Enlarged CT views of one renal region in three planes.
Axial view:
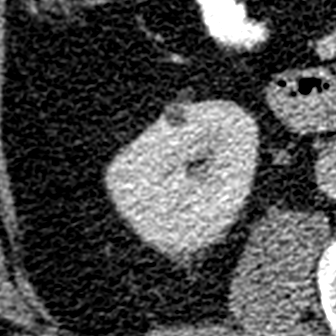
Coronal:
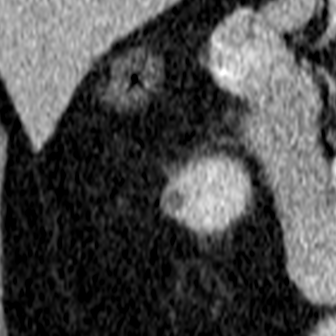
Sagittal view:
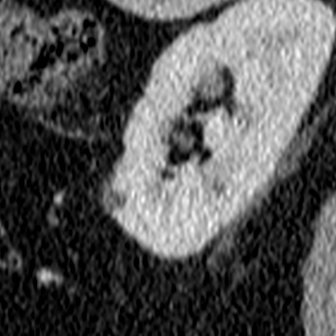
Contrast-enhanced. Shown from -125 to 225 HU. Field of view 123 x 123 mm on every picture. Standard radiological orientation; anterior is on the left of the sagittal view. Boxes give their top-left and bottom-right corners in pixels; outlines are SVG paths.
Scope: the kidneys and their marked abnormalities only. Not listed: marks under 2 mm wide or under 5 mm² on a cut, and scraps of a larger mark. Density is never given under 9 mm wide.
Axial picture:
Right kidney tissue: outline M201 101H233V103L252 120L257 130V160L255 162L253 182L250 189L246 191L245 199L238 208V213L233 220L222 229L216 239L199 247L198 250L192 254H180L174 251L172 247H165L156 242H149L141 235L138 224L124 213L116 195L112 193V189L109 184V168L119 159L124 149L134 144L146 130L153 127L160 120H166L173 127H184L188 123L186 113L193 104Z; the slice crosses its lower pole.
- Focal abnormality of the right kidney, anterior part, 1.3 x 1.0 cm, at x1=162 y1=92 x2=193 y2=129; attenuation near 25 HU, lower than the kidney tissue beside it (about 130 HU).
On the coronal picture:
Right kidney x1=168 y1=158 x2=251 y2=234.
Focal abnormality of the right kidney, lateral part, 1.1 x 0.8 cm, at x1=160 y1=188 x2=191 y2=212.
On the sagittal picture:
The right renal parenchyma is at x1=109 y1=0 x2=335 y2=260.
The right kidney has a focal abnormality of 1.1 x 1.0 cm, anterior lower pole, at x1=98 y1=185 x2=131 y2=213.
Focal abnormality of the right kidney, 0.7 x 0.5 cm, at x1=207 y1=180 x2=227 y2=200.
The focal abnormality at x1=162 y1=92 x2=193 y2=129 (axial), x1=160 y1=188 x2=191 y2=212 (coronal) and x1=98 y1=185 x2=131 y2=213 (sagittal) is one and the same: right kidney, anterior lower pole, 10 x 12 x 9 mm (transverse x AP x craniocaudal).